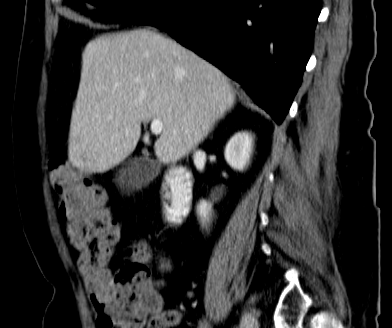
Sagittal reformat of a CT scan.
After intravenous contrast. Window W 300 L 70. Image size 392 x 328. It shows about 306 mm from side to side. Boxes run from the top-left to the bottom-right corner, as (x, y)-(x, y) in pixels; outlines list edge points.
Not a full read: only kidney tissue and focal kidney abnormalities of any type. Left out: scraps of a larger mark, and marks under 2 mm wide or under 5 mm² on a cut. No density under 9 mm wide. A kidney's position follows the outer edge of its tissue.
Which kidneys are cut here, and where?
Right kidney tissue: in two parts, outline (201, 200) (206, 200) (210, 204) (213, 210) (213, 219) (209, 228) (203, 228) (201, 226) (199, 218) (197, 216) (196, 212) (197, 204) and outline (241, 131) (251, 133) (254, 137) (254, 147) (252, 150) (249, 165) (243, 171) (239, 171) (235, 170) (229, 166) (225, 157) (225, 150) (228, 141) (231, 137).
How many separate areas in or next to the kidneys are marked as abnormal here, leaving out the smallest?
None to list on this cut.